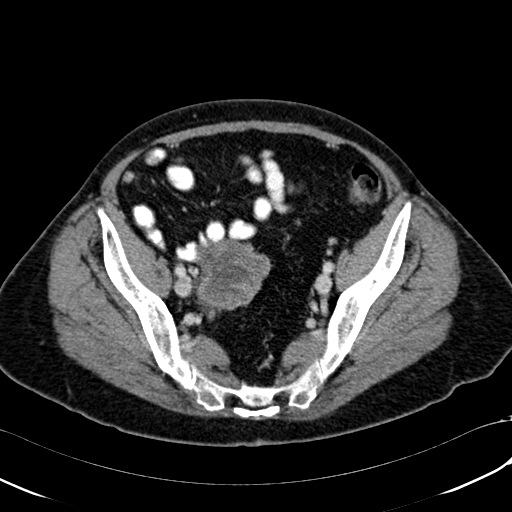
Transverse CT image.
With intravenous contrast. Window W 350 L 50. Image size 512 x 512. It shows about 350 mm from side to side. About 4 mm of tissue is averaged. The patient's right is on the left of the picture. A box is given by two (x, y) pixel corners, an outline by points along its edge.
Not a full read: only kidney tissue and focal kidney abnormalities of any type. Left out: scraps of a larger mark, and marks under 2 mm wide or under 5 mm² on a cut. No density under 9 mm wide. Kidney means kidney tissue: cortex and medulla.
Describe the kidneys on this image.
The slice lies below the level of the kidneys, by about 9 cm; no kidney tissue is cut.